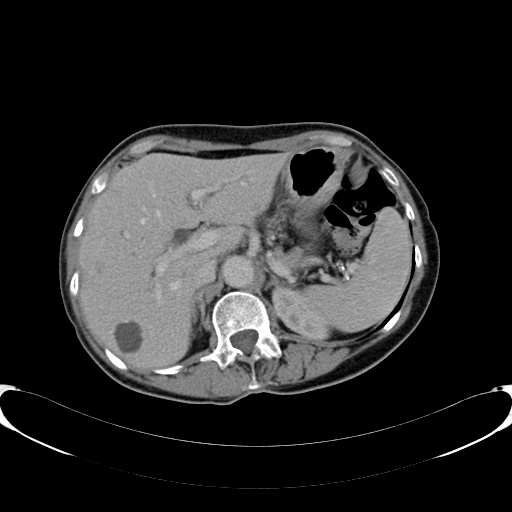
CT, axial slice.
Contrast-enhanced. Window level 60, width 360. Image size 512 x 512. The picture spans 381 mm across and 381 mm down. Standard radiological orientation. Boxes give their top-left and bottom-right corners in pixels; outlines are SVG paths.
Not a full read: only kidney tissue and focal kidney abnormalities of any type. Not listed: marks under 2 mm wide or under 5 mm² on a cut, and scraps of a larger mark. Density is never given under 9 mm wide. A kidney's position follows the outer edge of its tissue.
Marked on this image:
The right kidney is not seen on this cut. Left kidney tissue: outline M278 288L297 291L305 297L318 310L325 320L330 331L329 336L323 340H313L307 338L301 333L294 332L289 329L279 317L273 303V292Z; the slice crosses its upper third.
The left kidney shows no marked focal abnormality here.